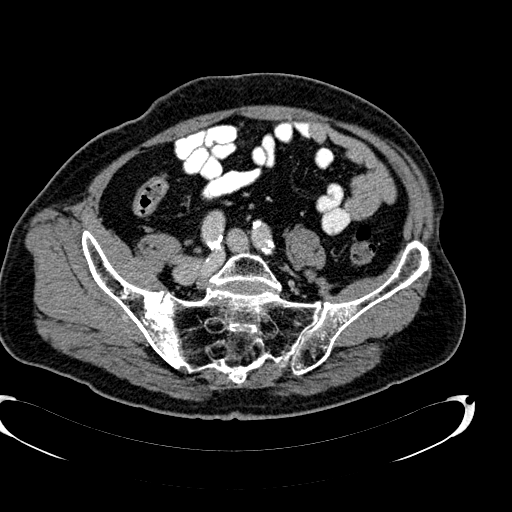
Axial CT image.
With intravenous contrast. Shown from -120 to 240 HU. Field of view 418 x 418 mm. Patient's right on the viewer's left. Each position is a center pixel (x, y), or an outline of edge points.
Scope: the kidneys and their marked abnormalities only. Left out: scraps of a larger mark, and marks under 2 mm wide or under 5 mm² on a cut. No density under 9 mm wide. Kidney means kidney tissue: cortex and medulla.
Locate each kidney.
The slice lies below the level of the kidneys, by roughly 7 cm; no kidney tissue is cut.
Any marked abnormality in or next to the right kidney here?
No.
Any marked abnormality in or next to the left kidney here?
No.